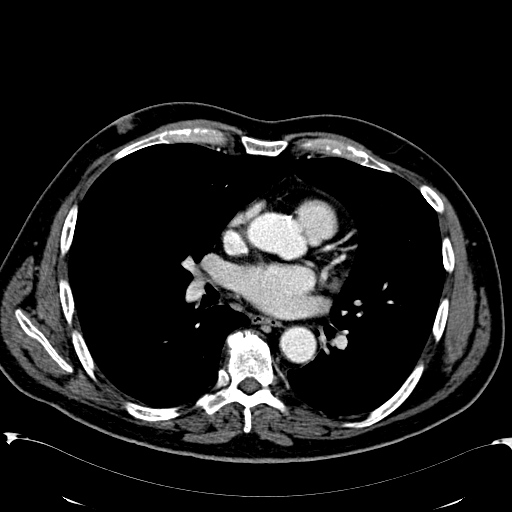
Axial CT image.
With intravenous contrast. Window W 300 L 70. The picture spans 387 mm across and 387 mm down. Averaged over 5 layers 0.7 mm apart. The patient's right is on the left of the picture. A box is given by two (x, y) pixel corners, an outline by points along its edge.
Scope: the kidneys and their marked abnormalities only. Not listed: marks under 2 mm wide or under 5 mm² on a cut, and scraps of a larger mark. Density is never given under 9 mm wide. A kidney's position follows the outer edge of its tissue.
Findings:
The slice lies above the level of the kidneys, by roughly 11 cm; no kidney tissue is cut.